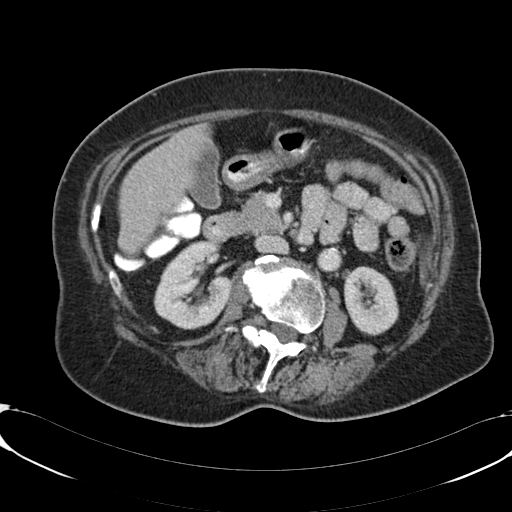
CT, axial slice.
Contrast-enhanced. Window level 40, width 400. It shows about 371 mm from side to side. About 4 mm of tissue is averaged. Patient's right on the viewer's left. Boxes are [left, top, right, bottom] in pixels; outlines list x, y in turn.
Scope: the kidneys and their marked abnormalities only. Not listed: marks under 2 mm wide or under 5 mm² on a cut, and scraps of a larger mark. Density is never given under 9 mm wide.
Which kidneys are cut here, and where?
The right renal parenchyma is at [153, 238, 233, 331]; the slice crosses its mid portion. Left kidney tissue: [342, 265, 400, 337], at the level of its lower pole.
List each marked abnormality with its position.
No focal abnormality is marked in either kidney on this image.